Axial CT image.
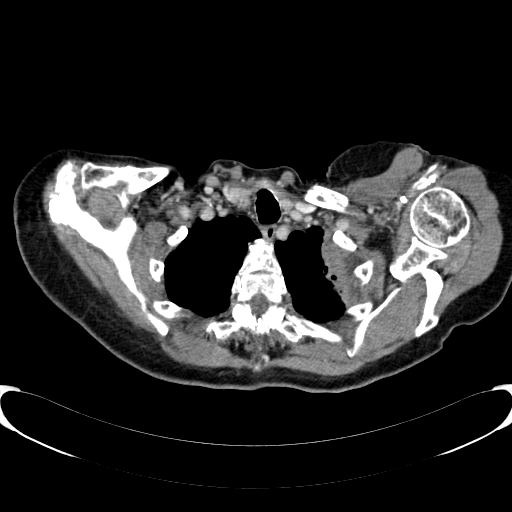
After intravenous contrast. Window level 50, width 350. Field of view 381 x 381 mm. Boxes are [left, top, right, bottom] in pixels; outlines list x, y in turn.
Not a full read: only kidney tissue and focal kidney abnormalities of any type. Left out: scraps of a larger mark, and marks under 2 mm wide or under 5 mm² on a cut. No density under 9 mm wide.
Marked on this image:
No kidney is on this slice, which lies roughly 18 cm above the level of the kidneys.